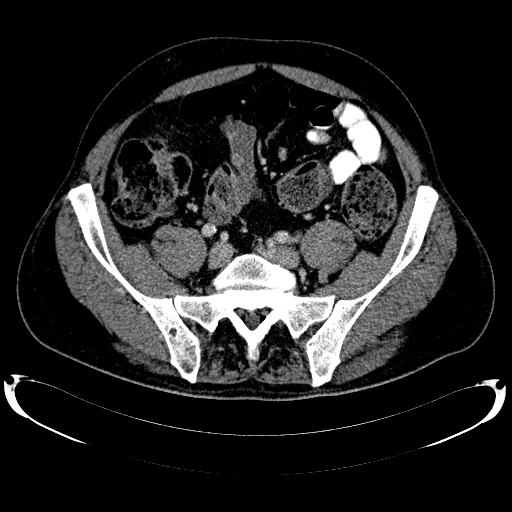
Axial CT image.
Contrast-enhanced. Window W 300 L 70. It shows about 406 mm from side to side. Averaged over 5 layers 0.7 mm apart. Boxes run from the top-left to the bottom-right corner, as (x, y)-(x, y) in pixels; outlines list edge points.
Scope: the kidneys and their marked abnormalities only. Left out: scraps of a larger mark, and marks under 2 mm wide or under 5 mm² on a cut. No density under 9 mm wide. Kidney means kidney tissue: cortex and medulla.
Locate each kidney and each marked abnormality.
This slice is about 7 cm below the level of the kidneys and shows no kidney.